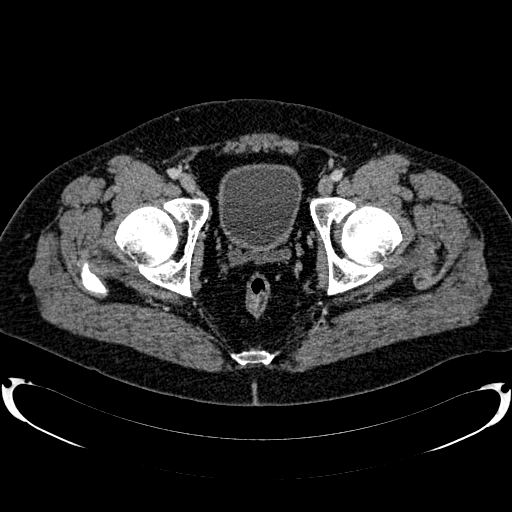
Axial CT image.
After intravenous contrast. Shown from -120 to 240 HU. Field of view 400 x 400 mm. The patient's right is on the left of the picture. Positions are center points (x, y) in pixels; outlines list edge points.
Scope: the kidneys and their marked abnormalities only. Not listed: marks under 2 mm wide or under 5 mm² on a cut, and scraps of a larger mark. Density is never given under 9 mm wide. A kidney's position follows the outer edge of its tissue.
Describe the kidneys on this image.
No kidney is on this slice, which lies roughly 18 cm below the level of the kidneys.